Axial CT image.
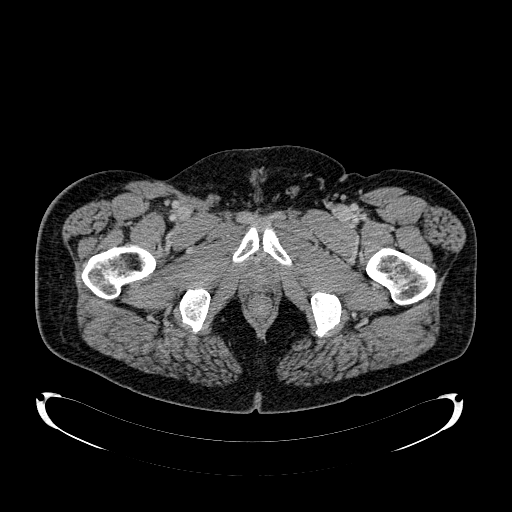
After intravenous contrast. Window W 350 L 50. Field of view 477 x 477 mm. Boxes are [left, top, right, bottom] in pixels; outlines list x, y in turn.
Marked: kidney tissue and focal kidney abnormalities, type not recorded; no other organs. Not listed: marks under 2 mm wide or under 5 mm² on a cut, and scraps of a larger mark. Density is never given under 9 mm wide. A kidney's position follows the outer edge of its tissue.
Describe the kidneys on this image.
The slice lies below the level of the kidneys, by about 24 cm; no kidney tissue is cut.